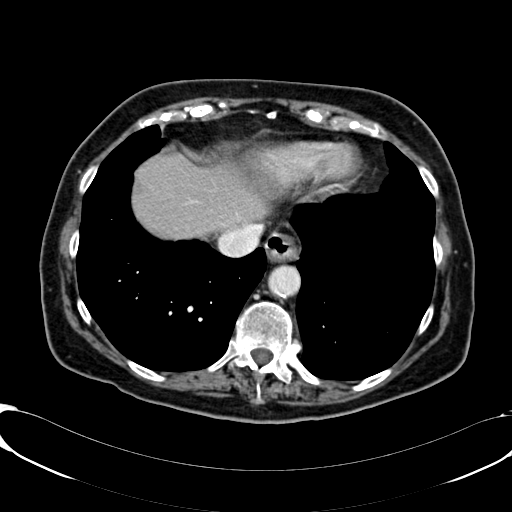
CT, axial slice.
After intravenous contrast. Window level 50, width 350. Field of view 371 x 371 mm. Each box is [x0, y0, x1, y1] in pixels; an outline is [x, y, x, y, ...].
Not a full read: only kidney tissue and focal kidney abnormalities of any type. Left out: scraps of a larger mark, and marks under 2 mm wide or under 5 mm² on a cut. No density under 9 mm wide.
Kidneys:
No kidney is on this slice, which lies about 3 cm above the level of the kidneys.